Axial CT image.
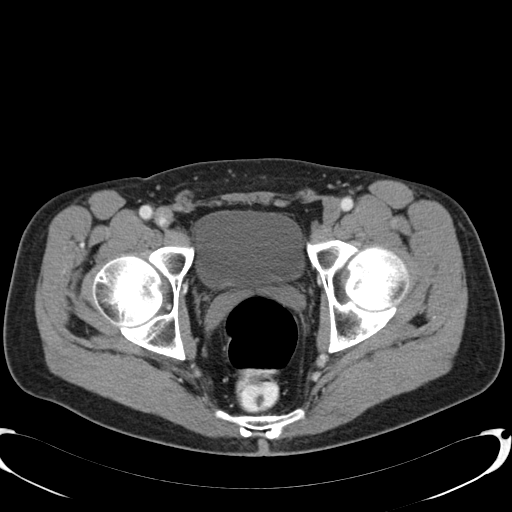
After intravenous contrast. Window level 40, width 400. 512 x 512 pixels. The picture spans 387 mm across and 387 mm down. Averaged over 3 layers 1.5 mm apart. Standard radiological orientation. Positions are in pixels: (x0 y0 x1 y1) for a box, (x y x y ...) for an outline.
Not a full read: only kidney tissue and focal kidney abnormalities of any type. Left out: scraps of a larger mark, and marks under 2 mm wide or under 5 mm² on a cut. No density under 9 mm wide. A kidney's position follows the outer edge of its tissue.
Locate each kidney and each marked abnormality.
No kidney is on this slice, which lies roughly 21 cm below the level of the kidney.